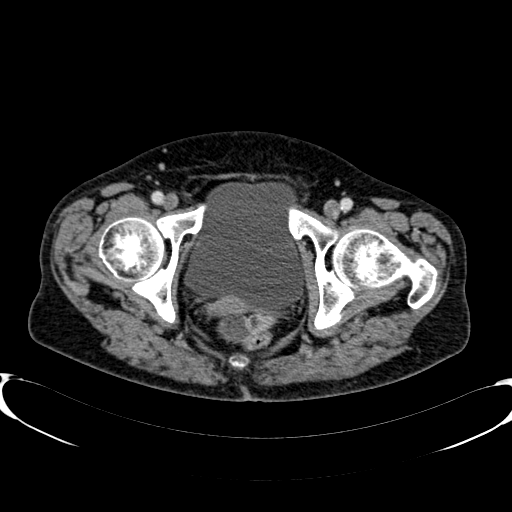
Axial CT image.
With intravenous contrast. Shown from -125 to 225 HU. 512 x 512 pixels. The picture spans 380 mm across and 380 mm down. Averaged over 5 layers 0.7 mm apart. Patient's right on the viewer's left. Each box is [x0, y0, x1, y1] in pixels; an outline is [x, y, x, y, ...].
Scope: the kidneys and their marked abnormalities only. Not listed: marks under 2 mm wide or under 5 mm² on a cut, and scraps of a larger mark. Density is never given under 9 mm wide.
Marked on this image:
This slice is about 14 cm below the level of the kidney and shows no kidney.